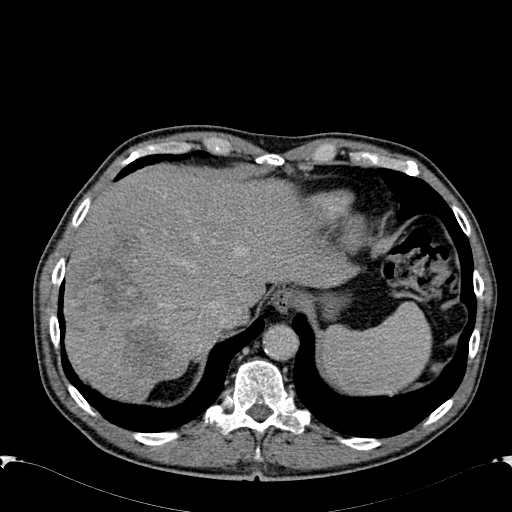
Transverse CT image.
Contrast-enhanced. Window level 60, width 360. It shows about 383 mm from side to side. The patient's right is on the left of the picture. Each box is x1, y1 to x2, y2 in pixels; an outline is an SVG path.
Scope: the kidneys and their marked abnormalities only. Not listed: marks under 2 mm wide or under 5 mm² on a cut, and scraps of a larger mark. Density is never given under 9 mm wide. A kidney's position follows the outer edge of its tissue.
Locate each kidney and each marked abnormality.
No kidney is on this slice, which lies less than 3 cm above the level of the kidneys.